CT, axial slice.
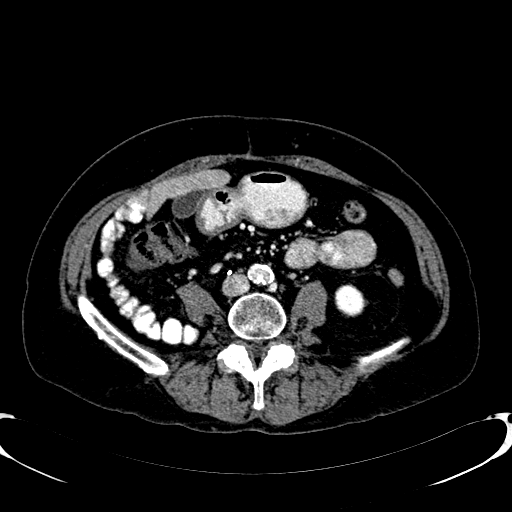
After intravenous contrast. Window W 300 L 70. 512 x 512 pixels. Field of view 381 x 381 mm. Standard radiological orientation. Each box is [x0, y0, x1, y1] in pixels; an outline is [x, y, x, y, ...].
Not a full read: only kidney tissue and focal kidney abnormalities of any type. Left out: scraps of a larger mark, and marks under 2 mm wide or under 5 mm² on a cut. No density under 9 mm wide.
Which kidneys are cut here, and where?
The right kidney is not seen on this cut. Left kidney tissue: [334, 283, 366, 316], at the level of its lower pole.
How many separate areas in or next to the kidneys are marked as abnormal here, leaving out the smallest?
None.
No abnormality is recorded in the left kidney on this cut.